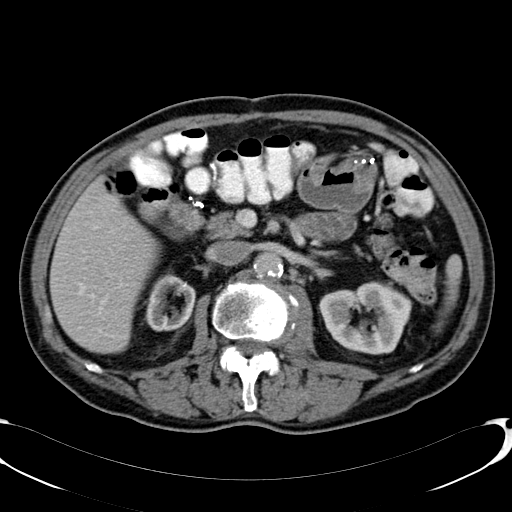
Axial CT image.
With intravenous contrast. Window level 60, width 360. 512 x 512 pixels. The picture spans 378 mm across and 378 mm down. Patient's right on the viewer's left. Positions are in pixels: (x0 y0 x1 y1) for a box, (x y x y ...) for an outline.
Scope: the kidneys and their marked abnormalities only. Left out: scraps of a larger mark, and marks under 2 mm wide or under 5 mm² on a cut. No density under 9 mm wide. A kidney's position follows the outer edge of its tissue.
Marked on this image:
The right renal parenchyma is at (146 274 197 333). The left renal parenchyma is at (318 280 414 356).
No focal abnormality is marked in either kidney on this image.